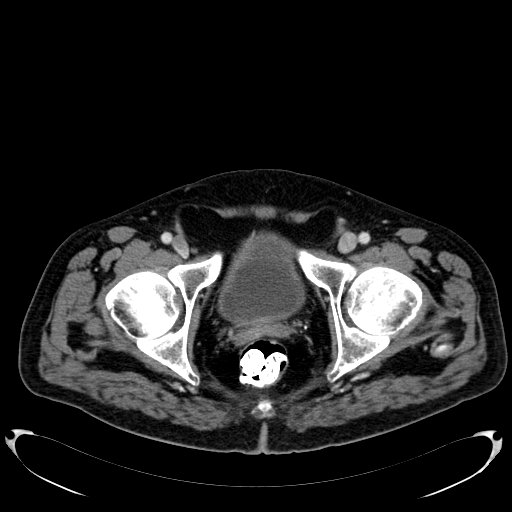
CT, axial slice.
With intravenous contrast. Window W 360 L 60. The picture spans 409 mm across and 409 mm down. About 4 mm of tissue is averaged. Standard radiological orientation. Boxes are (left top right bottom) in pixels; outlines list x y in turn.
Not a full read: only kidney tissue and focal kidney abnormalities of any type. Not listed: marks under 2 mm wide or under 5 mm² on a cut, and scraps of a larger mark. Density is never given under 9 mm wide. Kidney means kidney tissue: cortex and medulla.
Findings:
This slice is about 18 cm below the level of the kidneys and shows no kidney.